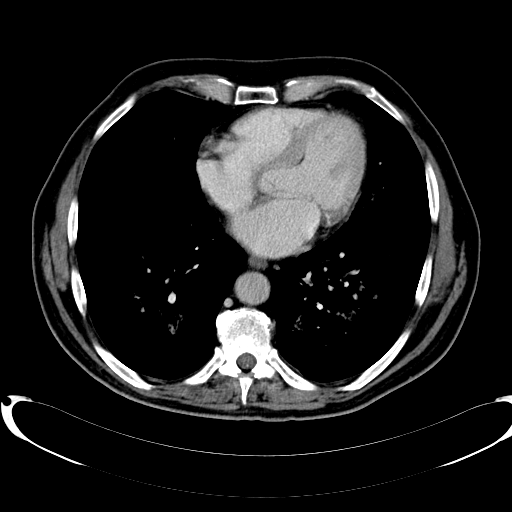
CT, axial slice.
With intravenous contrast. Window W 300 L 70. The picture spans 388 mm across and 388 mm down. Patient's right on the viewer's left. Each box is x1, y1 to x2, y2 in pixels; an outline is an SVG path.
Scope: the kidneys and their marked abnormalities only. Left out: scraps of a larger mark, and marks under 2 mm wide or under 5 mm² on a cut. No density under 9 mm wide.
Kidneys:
The slice lies above the level of the kidneys, by about 12 cm; no kidney tissue is cut.